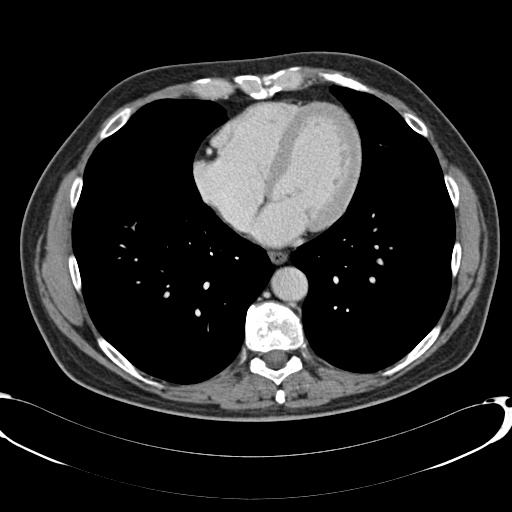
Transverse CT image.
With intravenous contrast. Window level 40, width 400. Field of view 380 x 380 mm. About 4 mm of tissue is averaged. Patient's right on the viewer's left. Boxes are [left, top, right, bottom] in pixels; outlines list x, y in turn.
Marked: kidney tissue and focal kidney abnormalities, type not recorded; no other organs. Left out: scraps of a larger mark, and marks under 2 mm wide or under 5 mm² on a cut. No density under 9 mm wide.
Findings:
No kidney is on this slice, which lies about 6 cm above the level of the kidneys.